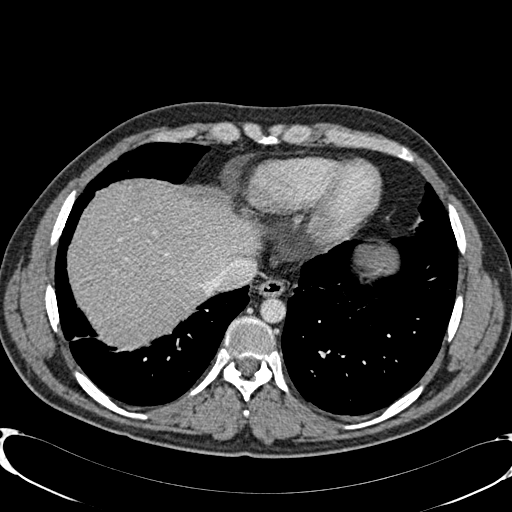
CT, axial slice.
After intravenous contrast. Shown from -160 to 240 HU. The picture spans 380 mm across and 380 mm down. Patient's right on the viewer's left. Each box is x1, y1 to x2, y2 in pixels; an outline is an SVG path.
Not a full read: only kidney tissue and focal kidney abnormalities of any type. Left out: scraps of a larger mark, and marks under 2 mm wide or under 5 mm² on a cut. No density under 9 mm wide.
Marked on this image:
No kidney is on this slice, which lies about 6 cm above the level of the kidneys.